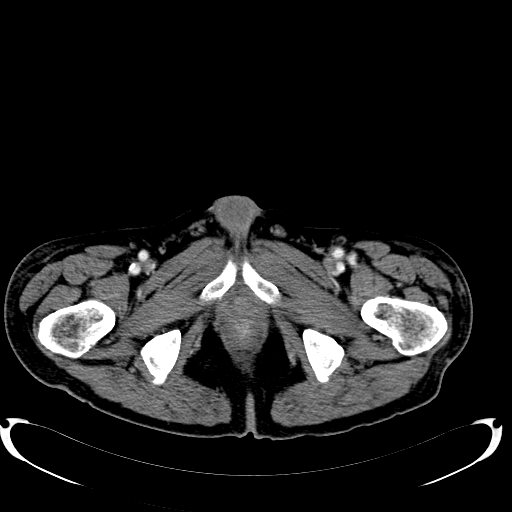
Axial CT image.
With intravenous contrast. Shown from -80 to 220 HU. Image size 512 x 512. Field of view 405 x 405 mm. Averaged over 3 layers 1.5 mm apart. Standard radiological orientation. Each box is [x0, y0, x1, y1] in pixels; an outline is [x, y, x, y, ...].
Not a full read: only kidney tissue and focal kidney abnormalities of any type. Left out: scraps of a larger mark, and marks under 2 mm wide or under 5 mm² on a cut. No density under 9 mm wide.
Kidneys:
No kidney is on this slice, which lies about 19 cm below the level of the kidney.